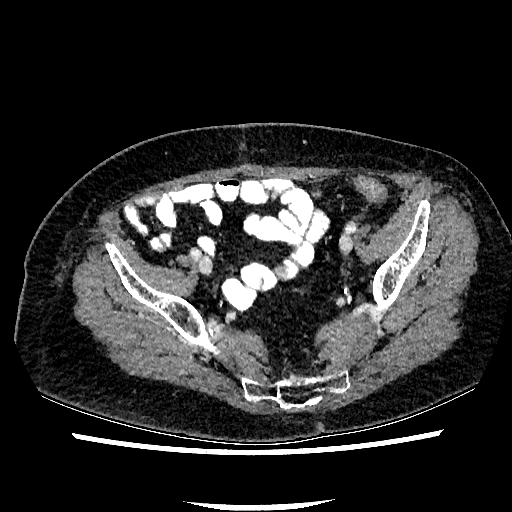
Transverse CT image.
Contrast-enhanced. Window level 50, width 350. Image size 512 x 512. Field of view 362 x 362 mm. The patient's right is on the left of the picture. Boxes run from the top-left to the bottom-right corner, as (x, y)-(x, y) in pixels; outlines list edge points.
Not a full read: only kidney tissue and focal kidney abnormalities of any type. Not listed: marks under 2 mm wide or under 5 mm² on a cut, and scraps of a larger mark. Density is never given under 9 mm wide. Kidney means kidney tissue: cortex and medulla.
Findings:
This slice is about 10 cm below the level of the kidneys and shows no kidney.